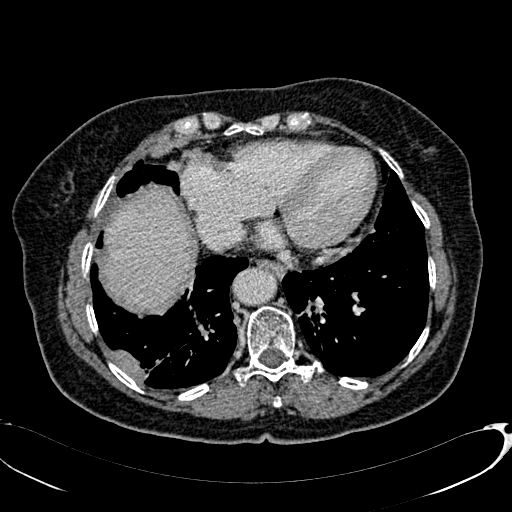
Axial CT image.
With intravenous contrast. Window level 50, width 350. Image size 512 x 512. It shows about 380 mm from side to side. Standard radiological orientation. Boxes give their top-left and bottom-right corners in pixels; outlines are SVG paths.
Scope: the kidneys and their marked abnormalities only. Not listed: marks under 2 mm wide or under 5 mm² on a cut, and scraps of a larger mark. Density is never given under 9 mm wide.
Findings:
No kidney is on this slice, which lies roughly 7 cm above the level of the kidneys.